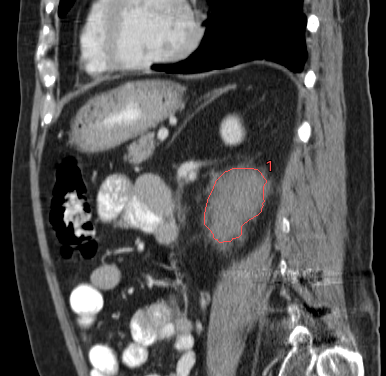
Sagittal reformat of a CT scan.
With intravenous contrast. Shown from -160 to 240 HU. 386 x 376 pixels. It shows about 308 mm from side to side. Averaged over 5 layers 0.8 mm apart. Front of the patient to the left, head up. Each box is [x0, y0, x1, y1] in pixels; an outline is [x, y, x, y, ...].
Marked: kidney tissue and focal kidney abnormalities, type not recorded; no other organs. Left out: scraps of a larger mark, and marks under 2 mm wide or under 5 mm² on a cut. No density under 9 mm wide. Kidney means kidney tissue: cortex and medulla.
Left kidney tissue: outline [229, 115, 234, 115, 238, 117, 242, 124, 243, 137, 237, 144, 226, 144, 221, 137, 222, 122].
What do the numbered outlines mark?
1. The left kidney has a focal lesion of 6.3 x 4.1 cm, on this cut it lies apart from the kidney tissue, which it reaches on other slices; about 45 HU inside.